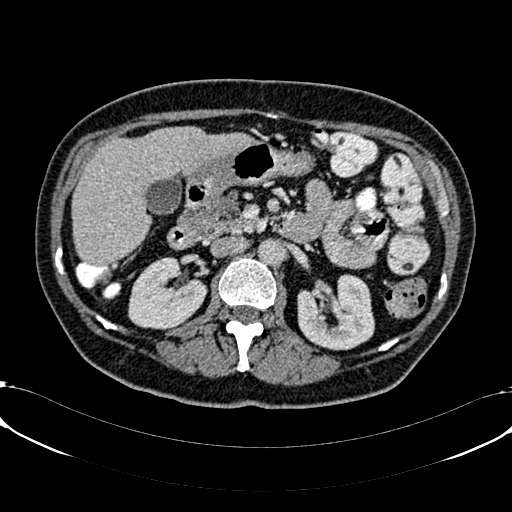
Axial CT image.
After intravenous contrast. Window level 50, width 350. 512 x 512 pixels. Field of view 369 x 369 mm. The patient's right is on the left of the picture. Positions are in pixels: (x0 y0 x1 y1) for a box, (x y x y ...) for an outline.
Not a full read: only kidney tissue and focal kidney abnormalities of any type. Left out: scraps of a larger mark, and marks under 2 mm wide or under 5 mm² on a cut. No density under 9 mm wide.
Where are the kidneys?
Right kidney tissue: (126 255 209 332), cut through its interpolar region. Left kidney (295 272 376 353); the slice crosses its interpolar region.
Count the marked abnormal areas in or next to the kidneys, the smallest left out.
None.
No focal abnormality is marked in either kidney on this image.